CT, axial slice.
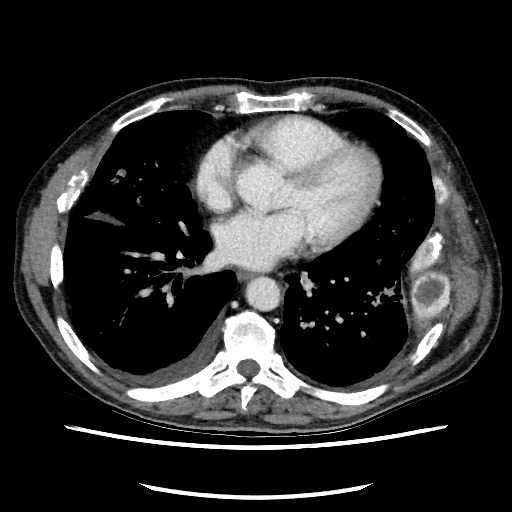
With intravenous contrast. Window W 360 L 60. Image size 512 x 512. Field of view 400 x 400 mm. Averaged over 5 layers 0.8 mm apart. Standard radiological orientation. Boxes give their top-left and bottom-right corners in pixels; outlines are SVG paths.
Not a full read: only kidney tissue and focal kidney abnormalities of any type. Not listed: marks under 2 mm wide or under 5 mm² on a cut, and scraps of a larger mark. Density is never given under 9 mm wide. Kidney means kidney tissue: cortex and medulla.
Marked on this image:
The slice lies above the level of the kidneys, by roughly 9 cm; no kidney tissue is cut.